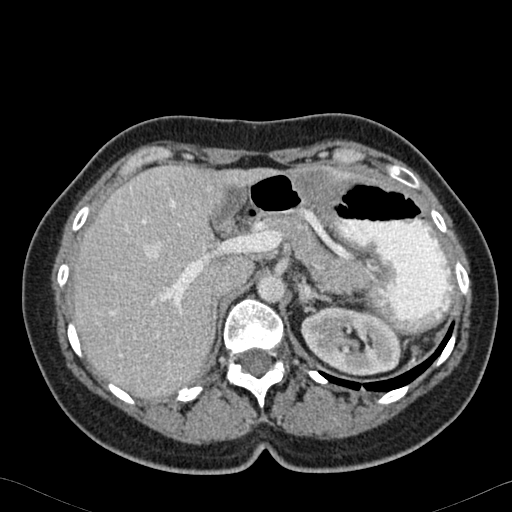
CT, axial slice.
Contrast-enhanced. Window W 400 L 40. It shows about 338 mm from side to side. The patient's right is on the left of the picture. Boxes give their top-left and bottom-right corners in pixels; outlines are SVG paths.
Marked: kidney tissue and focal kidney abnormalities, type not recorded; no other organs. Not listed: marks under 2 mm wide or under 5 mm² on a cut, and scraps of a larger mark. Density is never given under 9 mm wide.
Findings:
The right kidney is not seen on this cut. Left kidney tissue: outline M327 308H343L345 310H353L359 312L364 311L373 314L381 319L395 334L399 343L400 357L397 365L393 369L388 370L386 372H380L370 375H356L344 372L338 368L330 366L321 358L315 355L311 351L302 335V324L304 320L313 313Z, cut through its upper third.
No lesion is recorded in the left kidney on this cut.